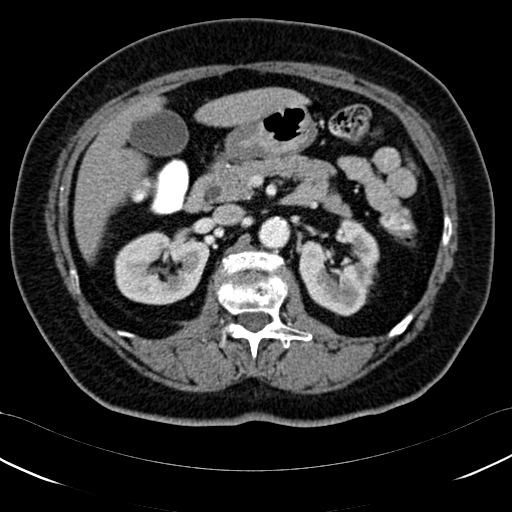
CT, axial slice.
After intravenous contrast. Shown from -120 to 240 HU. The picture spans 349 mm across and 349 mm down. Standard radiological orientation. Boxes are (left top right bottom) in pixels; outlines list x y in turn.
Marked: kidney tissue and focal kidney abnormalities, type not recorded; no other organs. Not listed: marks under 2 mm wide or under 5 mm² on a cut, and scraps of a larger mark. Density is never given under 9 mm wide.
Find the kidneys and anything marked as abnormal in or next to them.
Right kidney (114 230 212 307). The left renal parenchyma is at (296 218 380 318).
No lesion is recorded in the right kidney on this cut.